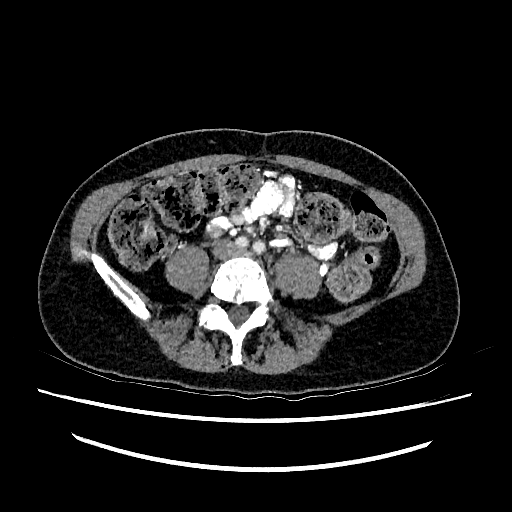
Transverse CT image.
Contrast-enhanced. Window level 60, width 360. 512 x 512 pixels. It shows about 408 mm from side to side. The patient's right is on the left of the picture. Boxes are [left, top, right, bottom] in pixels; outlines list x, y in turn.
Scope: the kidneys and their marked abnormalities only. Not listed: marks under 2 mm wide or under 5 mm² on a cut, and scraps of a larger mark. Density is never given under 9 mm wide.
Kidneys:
No kidney is on this slice, which lies about 3 cm below the level of the kidneys.